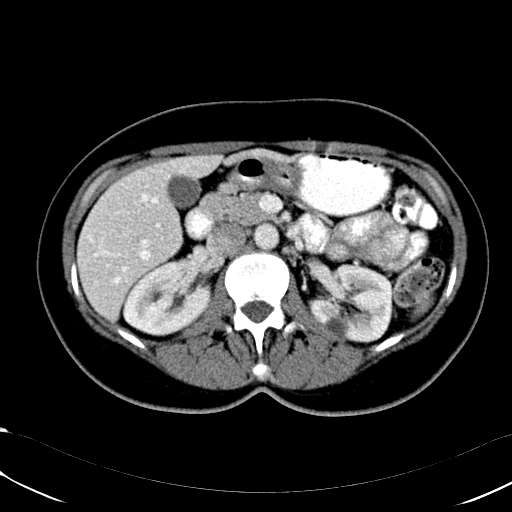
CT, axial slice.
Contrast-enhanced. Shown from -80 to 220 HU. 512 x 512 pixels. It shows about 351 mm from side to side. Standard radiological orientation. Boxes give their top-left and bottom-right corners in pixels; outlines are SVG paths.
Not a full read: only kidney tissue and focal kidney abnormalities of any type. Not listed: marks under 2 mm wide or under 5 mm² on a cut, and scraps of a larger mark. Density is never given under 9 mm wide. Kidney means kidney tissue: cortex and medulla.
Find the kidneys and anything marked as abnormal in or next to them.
Right kidney tissue: outline M172 261H185L188 265V272L181 282V284L188 292H192L198 283L210 285V300L206 311H204L203 314L190 325L183 328L182 330L176 331L174 334L152 335L143 333L142 331L131 327L125 321L124 315L125 302L127 301L131 290L147 274L151 273L153 270L161 267L162 265L171 263Z; the slice crosses its middle third. Left kidney tissue: outline M345 265H357L368 268L381 274L391 283L392 310L390 322L386 332L382 337L372 342H358L347 339V327L341 319L333 318L323 323L312 312L310 301L313 299H324L330 300L339 310L348 317H351L360 313L361 311L354 305L351 294L338 279V268Z, at the level of its middle third.
| Finding and side | Description | Size on this cut | Attenuation | Position |
|---|---|---|---|---|
| focal abnormality, left kidney | posteromedial part | 17 mm | about 20 HU inside, lower than the kidney tissue beside it (about 130 HU) | x1=324 y1=317 x2=348 y2=338 |
No focal abnormality is recorded in the right kidney on this cut.